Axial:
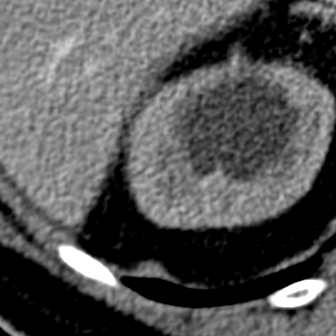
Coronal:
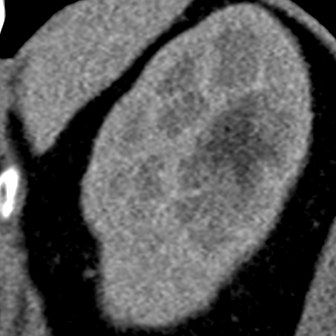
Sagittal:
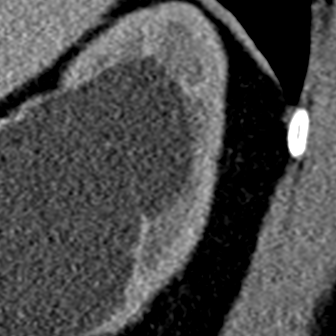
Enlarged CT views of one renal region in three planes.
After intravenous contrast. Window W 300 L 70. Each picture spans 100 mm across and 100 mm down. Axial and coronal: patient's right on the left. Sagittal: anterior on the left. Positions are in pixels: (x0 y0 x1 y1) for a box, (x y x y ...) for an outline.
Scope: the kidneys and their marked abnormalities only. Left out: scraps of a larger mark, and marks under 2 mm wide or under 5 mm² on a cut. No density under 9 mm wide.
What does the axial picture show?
Right kidney tissue: outline (277 67 298 67 303 69 326 89 334 103 334 130 329 144 329 153 324 157 324 163 317 176 299 200 276 218 263 219 245 228 172 229 153 219 142 216 145 210 130 188 128 176 130 130 140 107 160 87 166 86 180 78 209 74 221 77 224 84 202 105 192 118 189 139 194 162 198 169 207 176 253 173 270 166 279 157 294 128 294 113 292 109 284 97 274 88 267 76 270 69), cut through its upper third.
No focal abnormality is marked in the right kidney on this image.
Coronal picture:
Right kidney tissue: outline (242 3 254 3 260 6 287 26 296 54 302 62 308 85 311 133 303 152 300 166 277 216 267 235 254 252 226 277 194 313 163 325 136 323 126 318 115 306 105 300 97 242 84 202 85 183 92 152 120 101 139 83 154 56 160 50 184 32 218 11).
No focal abnormality is marked in the right kidney on this image.
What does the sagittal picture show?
Right kidney tissue: outline (170 2 183 2 193 5 215 26 228 60 228 89 224 97 226 124 221 142 218 182 214 193 209 199 206 215 194 248 185 265 167 285 158 291 141 310 133 314 125 323 124 302 128 283 134 269 134 246 137 232 146 215 186 182 193 161 191 140 189 132 181 119 178 99 171 83 167 75 154 65 129 64 89 82 76 85 71 83 69 72 76 60 98 35 110 25 146 7).
No focal abnormality is marked in the right kidney on this image.